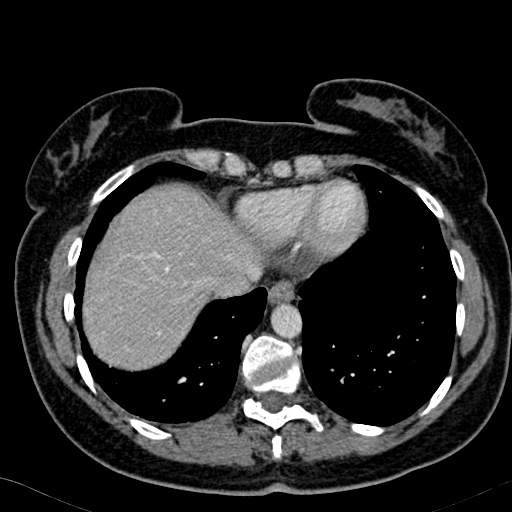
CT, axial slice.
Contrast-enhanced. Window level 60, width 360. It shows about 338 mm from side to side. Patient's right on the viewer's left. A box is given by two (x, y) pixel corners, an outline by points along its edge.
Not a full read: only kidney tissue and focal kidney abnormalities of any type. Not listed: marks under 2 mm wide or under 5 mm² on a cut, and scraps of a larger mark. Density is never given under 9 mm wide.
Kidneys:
This slice is roughly 3 cm above the level of the kidneys and shows no kidney.